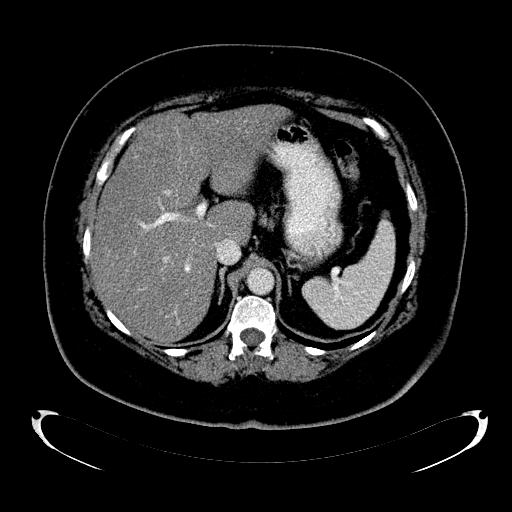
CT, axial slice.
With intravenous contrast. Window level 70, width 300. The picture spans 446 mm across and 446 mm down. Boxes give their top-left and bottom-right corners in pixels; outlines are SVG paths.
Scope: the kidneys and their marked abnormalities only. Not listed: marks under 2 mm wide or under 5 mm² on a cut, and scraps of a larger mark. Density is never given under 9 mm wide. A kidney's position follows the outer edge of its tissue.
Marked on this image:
The slice lies above the level of the kidneys, by less than 3 cm; no kidney tissue is cut.